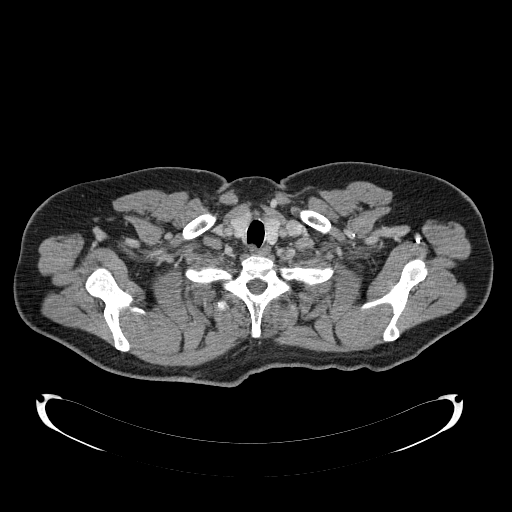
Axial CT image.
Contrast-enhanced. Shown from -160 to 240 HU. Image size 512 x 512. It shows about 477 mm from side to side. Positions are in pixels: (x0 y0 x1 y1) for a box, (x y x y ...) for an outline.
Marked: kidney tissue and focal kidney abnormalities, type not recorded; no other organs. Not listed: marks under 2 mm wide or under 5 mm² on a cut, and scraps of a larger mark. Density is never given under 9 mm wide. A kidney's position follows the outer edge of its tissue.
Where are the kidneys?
No kidney is on this slice, which lies roughly 25 cm above the level of the kidneys.
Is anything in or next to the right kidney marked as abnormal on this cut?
No.
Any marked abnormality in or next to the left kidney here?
No.